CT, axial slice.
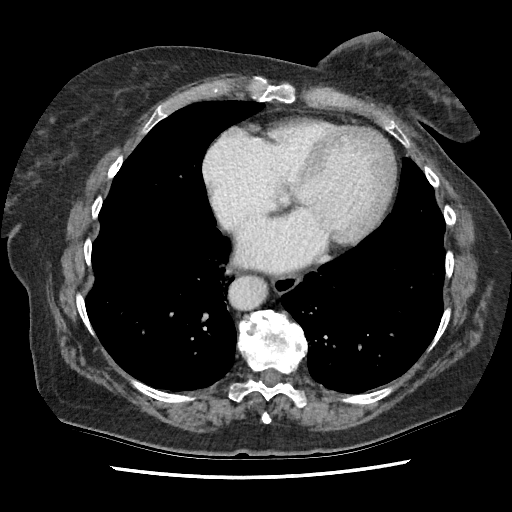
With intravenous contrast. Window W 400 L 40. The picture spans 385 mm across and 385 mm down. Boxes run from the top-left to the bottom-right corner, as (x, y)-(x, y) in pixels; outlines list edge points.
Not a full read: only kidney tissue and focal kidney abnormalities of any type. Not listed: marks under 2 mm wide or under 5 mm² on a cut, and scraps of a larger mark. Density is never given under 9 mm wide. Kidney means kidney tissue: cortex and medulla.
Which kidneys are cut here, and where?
No kidney is on this slice, which lies roughly 3 cm above the level of the kidneys.
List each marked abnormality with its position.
None.